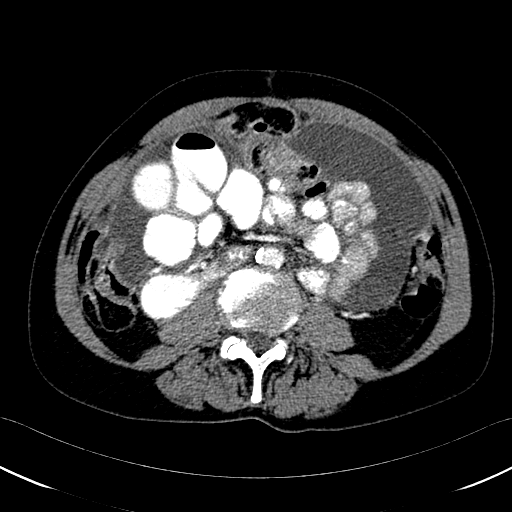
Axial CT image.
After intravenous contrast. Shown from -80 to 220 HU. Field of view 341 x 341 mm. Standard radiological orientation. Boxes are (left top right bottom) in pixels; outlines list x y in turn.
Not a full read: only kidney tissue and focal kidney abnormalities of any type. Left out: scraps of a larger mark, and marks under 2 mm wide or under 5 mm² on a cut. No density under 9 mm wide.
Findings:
No kidney is on this slice, which lies less than 3 cm below the level of the kidneys.